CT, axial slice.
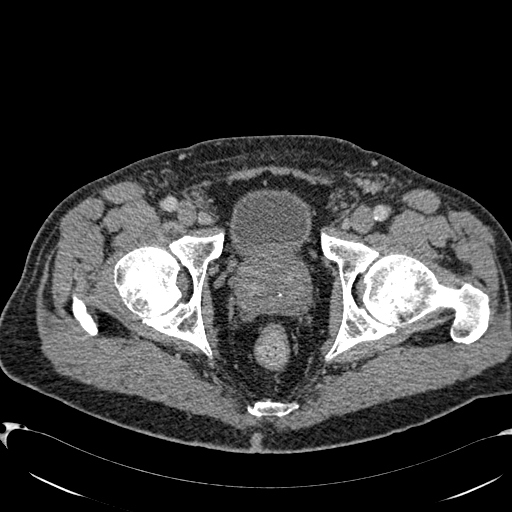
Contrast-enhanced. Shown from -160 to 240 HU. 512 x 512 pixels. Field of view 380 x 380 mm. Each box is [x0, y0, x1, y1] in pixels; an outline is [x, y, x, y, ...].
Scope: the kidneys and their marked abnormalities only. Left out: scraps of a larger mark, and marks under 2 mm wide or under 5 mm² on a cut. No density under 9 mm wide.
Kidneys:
The slice lies below the level of the kidney, by roughly 18 cm; no kidney tissue is cut.